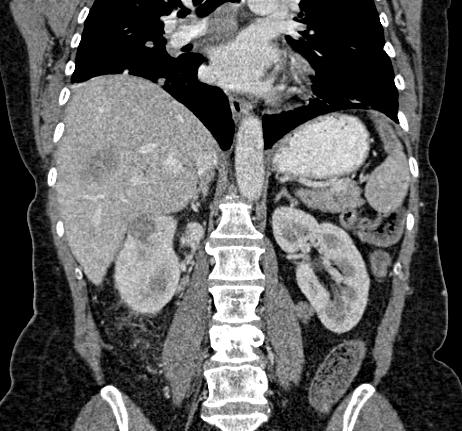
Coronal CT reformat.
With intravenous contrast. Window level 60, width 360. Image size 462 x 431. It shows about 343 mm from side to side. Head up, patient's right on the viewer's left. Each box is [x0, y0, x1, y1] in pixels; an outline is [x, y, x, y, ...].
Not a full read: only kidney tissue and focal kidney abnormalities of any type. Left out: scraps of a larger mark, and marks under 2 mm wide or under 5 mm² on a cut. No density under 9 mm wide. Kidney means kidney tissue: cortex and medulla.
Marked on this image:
Right kidney tissue: outline [159, 215, 170, 216, 175, 221, 178, 242, 175, 253, 179, 258, 181, 272, 177, 289, 171, 300, 154, 316, 143, 316, 132, 312, 131, 309, 122, 300, 119, 291, 116, 287, 115, 281, 116, 261, 127, 244, 126, 239, 129, 236, 141, 240, 146, 239, 154, 230, 154, 223, 149, 218, 152, 216]. Left kidney [271, 205, 372, 336].
| Finding | Site and notes | Size | Density | Location |
|---|---|---|---|---|
| focal abnormality, right kidney | lateral part | 21 mm | average density 65 HU, hypodense to the adjacent parenchyma (125 HU) | [126, 217, 155, 241] |
No focal abnormality is marked in the left kidney on this image.